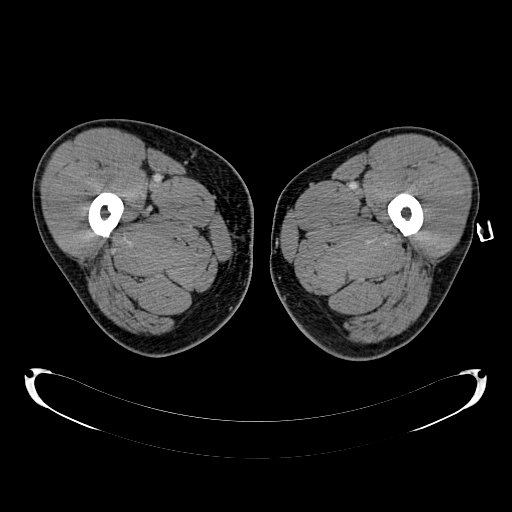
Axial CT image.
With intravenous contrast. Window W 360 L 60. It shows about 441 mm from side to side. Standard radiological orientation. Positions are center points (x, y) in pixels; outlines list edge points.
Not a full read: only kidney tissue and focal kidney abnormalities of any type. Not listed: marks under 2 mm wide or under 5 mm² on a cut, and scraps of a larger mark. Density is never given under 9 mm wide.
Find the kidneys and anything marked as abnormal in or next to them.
This slice is about 27 cm below the level of the kidneys and shows no kidney.